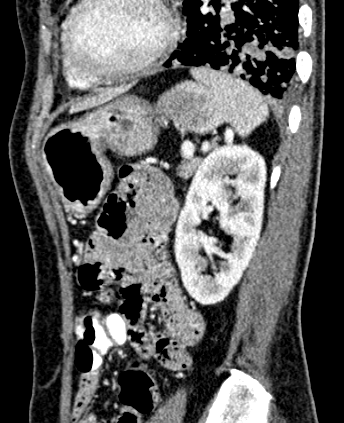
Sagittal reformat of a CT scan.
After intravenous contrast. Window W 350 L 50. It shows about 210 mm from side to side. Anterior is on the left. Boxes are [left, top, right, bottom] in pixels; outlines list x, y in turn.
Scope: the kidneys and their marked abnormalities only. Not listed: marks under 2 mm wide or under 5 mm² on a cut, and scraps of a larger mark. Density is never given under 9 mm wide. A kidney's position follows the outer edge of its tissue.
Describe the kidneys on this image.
Left kidney tissue: [172, 142, 269, 307].
The left kidney shows no marked focal abnormality here.